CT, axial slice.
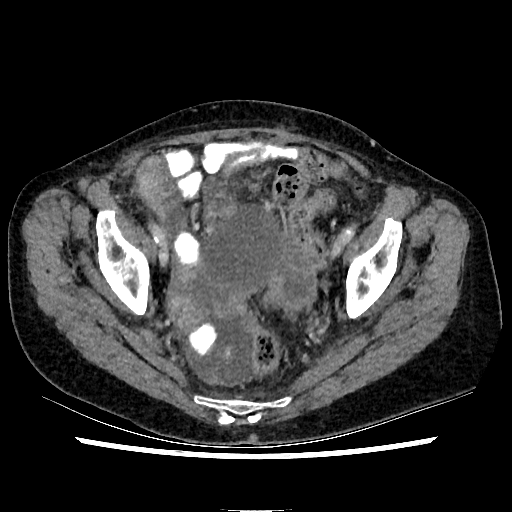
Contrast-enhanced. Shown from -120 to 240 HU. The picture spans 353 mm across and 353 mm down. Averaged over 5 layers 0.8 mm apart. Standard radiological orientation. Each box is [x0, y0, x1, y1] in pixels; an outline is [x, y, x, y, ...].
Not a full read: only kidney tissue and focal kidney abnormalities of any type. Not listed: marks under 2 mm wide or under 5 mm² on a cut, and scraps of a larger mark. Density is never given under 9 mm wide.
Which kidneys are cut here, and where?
This slice is roughly 12 cm below the level of the kidneys and shows no kidney.
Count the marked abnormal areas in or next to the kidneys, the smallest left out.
None.